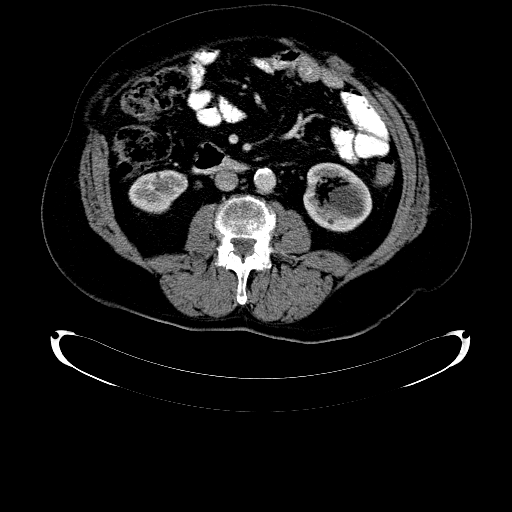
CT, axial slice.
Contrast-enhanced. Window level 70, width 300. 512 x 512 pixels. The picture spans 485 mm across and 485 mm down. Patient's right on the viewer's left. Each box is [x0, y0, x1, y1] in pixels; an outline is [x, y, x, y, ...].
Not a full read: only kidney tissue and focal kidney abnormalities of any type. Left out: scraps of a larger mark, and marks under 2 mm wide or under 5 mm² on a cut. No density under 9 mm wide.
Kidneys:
Right kidney tissue: outline [165, 170, 171, 170, 183, 174, 188, 181, 187, 189, 175, 199, 170, 208, 166, 212, 153, 213, 136, 207, 132, 203, 129, 193, 132, 185, 140, 176, 156, 172, 156, 176, 158, 178, 158, 172], at the level of its lower pole. Left kidney tissue: outline [320, 163, 335, 163, 353, 172, 361, 179, 368, 188, 369, 192, 371, 193, 373, 203, 372, 212, 367, 219, 354, 230, 339, 232, 326, 229, 312, 220, 307, 213, 303, 201, 304, 194, 308, 187, 307, 173, 311, 167].
- Right renal lesion, at [155, 172, 160, 179]; under 5 mm on this cut.
- Right renal lesion, at [183, 174, 188, 179]; seen only at its margin on this cut.
- Lesion of the left kidney, posterior part, 8 x 6 mm, at [326, 216, 335, 226].
- 37 x 29 mm lesion of the left kidney, lateral part, at [328, 184, 365, 218]; average density 15 HU, hypodense to the adjacent parenchyma (110 HU).